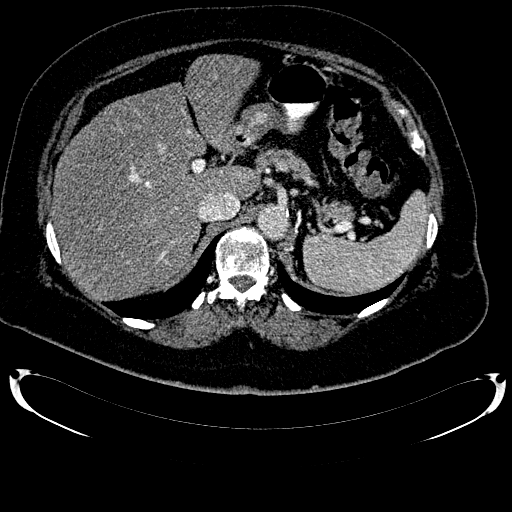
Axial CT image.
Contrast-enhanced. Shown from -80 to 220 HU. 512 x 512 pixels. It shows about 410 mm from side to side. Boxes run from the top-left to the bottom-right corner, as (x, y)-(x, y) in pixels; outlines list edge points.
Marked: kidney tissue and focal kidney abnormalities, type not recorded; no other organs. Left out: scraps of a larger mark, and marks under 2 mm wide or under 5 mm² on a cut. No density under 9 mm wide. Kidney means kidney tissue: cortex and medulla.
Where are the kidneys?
The slice lies above the level of the kidney, by roughly 4 cm; no kidney tissue is cut.
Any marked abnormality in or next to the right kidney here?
No.
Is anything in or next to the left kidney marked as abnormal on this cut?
No.